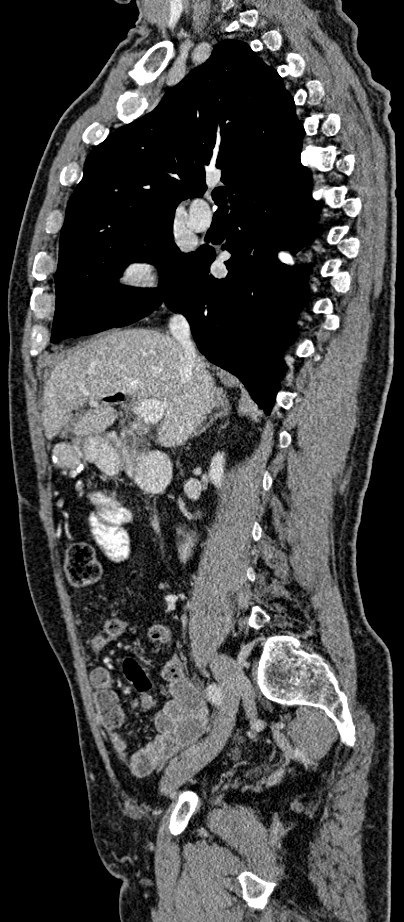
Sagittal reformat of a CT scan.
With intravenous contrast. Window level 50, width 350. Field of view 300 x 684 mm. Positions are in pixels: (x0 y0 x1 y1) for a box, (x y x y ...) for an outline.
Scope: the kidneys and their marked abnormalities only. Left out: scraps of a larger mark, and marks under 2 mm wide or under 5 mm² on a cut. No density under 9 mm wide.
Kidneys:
Right kidney tissue: in two parts, outline (179 529 194 529 197 530 200 535 200 540 195 547 194 552 186 562 182 562 180 560 179 554 177 552 177 538) and outline (218 453 224 453 225 454 225 463 224 464 225 481 218 486 213 484 209 479 209 466 211 463 211 459).
No focal lesion is recorded in the right kidney on this cut.